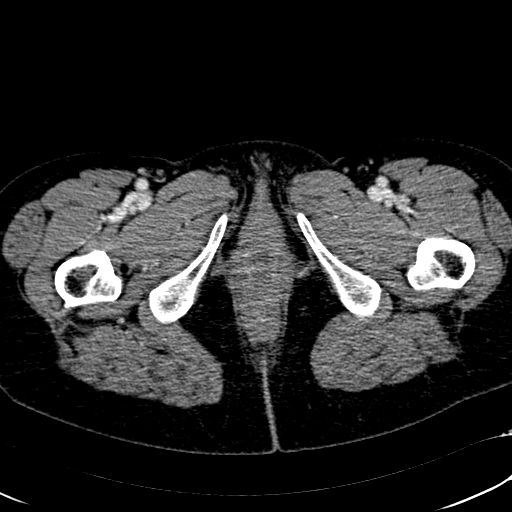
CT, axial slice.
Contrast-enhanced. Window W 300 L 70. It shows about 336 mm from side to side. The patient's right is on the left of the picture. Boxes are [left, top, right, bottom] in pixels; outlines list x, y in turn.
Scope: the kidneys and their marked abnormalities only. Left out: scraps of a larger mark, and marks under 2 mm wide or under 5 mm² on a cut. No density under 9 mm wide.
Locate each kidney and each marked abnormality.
No kidney is on this slice, which lies roughly 21 cm below the level of the kidneys.